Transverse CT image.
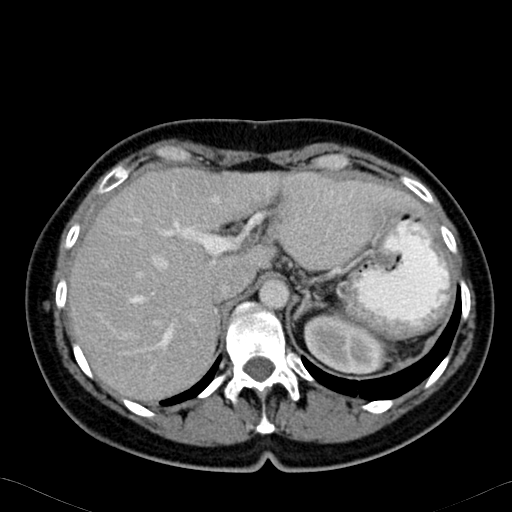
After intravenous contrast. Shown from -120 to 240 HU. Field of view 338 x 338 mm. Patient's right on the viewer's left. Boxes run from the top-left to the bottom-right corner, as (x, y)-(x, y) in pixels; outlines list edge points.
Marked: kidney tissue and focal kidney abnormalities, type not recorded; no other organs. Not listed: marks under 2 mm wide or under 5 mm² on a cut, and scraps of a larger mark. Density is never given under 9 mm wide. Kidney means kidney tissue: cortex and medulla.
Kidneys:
The right kidney is not seen on this cut. Left kidney tissue: (303, 315)-(387, 376), at the level of its upper pole.
The left kidney shows no marked focal lesion here.